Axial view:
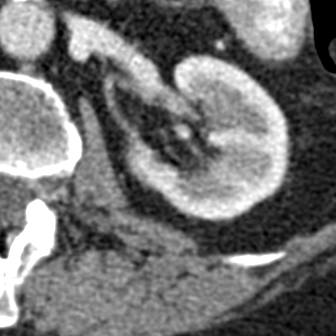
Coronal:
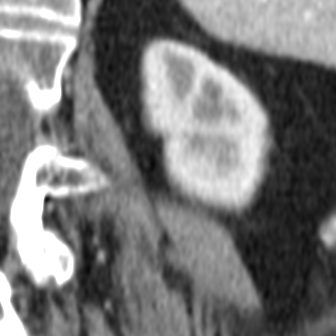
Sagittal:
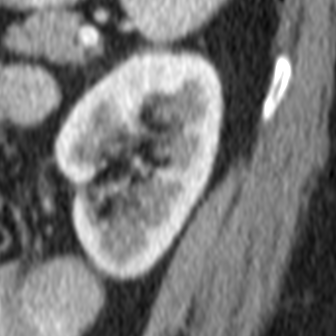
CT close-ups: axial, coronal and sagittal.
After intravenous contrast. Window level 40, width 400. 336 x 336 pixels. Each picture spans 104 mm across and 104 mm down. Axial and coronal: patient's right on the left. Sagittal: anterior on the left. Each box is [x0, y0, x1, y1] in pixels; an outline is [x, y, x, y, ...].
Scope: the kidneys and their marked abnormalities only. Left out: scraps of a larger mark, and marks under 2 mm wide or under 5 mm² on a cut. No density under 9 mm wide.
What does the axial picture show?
Left kidney tissue: outline [197, 54, 205, 54, 209, 58, 215, 58, 225, 64, 235, 66, 247, 80, 253, 80, 263, 90, 267, 98, 280, 111, 280, 115, 288, 123, 286, 131, 286, 175, 283, 175, 276, 182, 276, 188, 272, 192, 257, 201, 251, 209, 247, 209, 245, 213, 233, 219, 206, 219, 196, 215, 188, 215, 168, 199, 159, 188, 146, 186, 142, 180, 137, 178, 127, 163, 127, 141, 137, 141, 147, 145, 188, 181, 198, 180, 200, 174, 206, 168, 206, 163, 217, 155, 217, 148, 210, 140, 210, 130, 204, 121, 205, 118, 196, 109, 194, 103, 182, 95, 178, 81, 175, 78, 178, 67, 189, 62, 185, 59, 193, 58]; the slice crosses its mid portion.
The left kidney shows no marked lesion here.
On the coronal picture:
Left kidney tissue: outline [162, 38, 169, 38, 192, 46, 209, 60, 227, 71, 257, 101, 259, 118, 265, 130, 263, 166, 256, 190, 246, 200, 230, 202, 210, 200, 195, 195, 172, 175, 170, 171, 171, 162, 167, 152, 167, 141, 156, 131, 149, 117, 145, 94, 145, 67, 149, 57, 149, 48].
The left kidney shows no marked lesion here.
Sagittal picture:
Left kidney tissue: outline [151, 52, 174, 52, 193, 55, 203, 60, 215, 70, 223, 93, 223, 115, 215, 162, 204, 181, 201, 192, 178, 230, 160, 256, 140, 274, 127, 279, 118, 279, 108, 274, 96, 264, 78, 234, 77, 228, 72, 224, 72, 207, 76, 190, 65, 171, 58, 165, 54, 155, 54, 145, 58, 135, 68, 121, 77, 100, 121, 65].
No lesion is recorded in the left kidney on this cut.